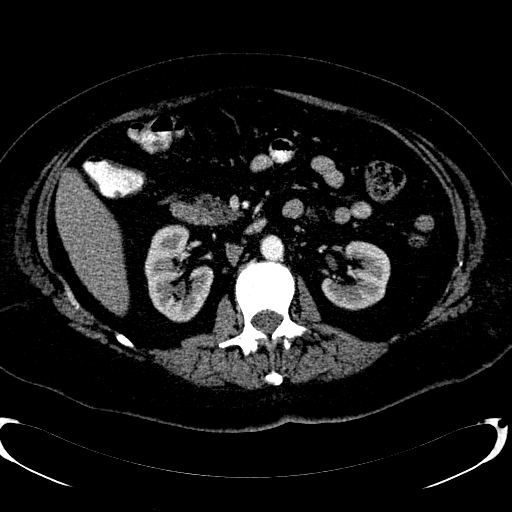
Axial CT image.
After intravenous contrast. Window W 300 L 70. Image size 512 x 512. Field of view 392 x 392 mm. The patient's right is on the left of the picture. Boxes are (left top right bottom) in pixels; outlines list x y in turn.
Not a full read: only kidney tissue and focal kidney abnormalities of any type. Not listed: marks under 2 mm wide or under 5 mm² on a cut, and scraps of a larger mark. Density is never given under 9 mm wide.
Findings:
The right renal parenchyma is at (142 223 215 324). The left renal parenchyma is at (320 239 392 311), cut through its interpolar region.
No focal lesion is recorded in either kidney on this cut.